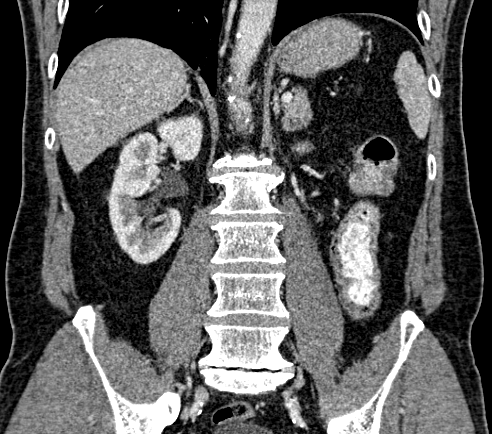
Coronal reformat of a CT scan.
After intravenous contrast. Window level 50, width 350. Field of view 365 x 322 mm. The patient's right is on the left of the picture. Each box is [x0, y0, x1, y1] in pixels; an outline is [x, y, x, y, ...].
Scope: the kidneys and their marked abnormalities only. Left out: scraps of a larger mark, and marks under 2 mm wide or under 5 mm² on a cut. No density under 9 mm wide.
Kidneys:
Right kidney tissue: in two parts, outline [145, 132, 155, 136, 157, 141, 157, 166, 159, 168, 154, 175, 145, 176, 146, 177, 152, 180, 150, 184, 153, 188, 143, 193, 135, 201, 137, 203, 138, 214, 143, 218, 142, 224, 148, 230, 160, 230, 166, 223, 165, 214, 172, 209, 176, 210, 181, 217, 179, 232, 177, 233, 172, 244, 162, 256, 155, 261, 147, 264, 135, 262, 122, 248, 122, 246, 119, 244, 117, 233, 112, 227, 110, 220, 110, 197, 112, 186, 116, 178, 117, 168, 121, 165, 121, 155, 123, 150, 131, 141, 135, 140, 138, 137, 138, 135, 141, 135] and outline [179, 118, 192, 118, 194, 120, 199, 121, 202, 126, 202, 135, 198, 149, 198, 154, 194, 158, 189, 160, 182, 160, 174, 154, 174, 150, 161, 137, 159, 128, 165, 123, 176, 121]. The left kidney is absent.
The right kidney shows no marked lesion here.